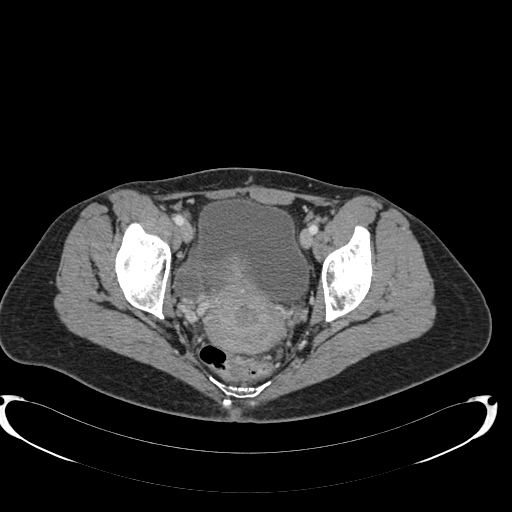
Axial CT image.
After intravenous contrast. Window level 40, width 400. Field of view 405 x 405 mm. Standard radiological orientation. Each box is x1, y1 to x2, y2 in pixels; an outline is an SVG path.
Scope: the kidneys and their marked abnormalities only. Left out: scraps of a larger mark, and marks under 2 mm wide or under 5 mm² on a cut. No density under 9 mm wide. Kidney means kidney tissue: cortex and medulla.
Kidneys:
No kidney is on this slice, which lies roughly 15 cm below the level of the kidney.